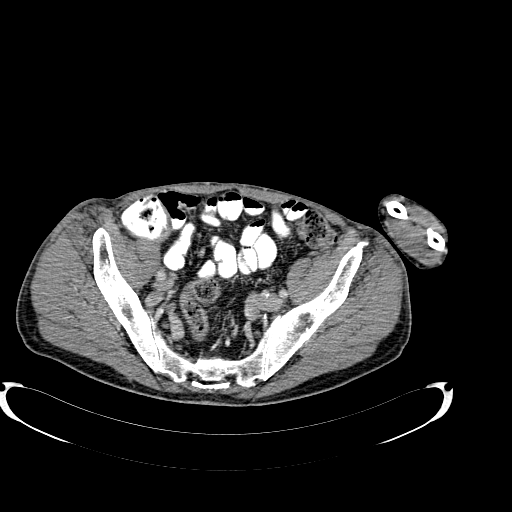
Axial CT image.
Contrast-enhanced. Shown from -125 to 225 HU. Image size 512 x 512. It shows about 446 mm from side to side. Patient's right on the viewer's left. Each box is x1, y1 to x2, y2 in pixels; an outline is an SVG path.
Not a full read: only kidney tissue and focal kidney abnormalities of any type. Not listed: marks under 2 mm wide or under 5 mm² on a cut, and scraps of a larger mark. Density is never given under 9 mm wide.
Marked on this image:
No kidney is on this slice, which lies about 10 cm below the level of the kidneys.